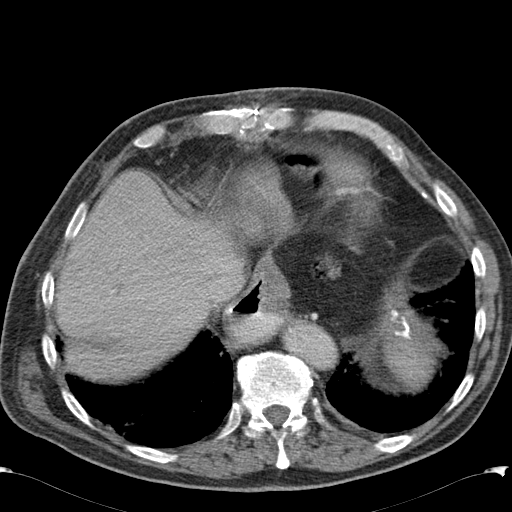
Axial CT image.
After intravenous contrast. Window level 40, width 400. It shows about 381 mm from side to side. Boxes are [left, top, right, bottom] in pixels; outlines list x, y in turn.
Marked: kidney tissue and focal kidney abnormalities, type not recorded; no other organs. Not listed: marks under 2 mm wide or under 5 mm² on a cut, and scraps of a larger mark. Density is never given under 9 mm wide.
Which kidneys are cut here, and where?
No kidney is on this slice, which lies roughly 4 cm above the level of the kidneys.
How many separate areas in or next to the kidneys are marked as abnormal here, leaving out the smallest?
None.